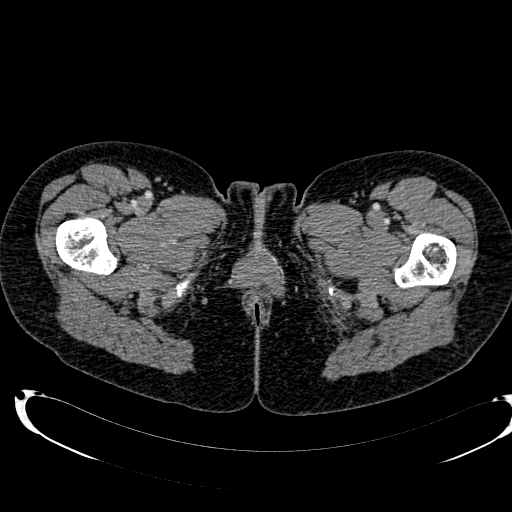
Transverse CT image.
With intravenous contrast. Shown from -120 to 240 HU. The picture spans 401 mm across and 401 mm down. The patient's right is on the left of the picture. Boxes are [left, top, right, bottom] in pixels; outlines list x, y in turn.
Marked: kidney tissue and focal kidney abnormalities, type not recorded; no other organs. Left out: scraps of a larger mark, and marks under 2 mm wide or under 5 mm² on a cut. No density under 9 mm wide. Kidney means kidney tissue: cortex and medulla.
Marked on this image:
This slice is roughly 20 cm below the level of the kidneys and shows no kidney.